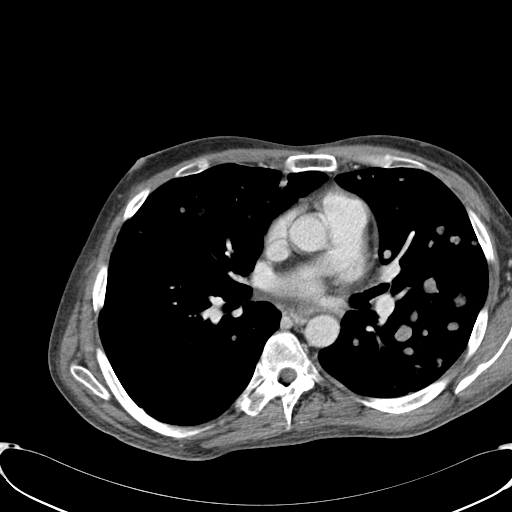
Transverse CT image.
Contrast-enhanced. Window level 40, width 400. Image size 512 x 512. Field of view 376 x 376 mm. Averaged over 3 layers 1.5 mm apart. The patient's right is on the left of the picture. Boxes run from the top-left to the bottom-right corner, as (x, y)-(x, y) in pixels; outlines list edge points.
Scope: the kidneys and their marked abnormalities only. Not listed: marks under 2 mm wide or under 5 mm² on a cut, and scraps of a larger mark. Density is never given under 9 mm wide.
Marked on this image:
The slice lies above the level of the kidneys, by roughly 14 cm; no kidney tissue is cut.